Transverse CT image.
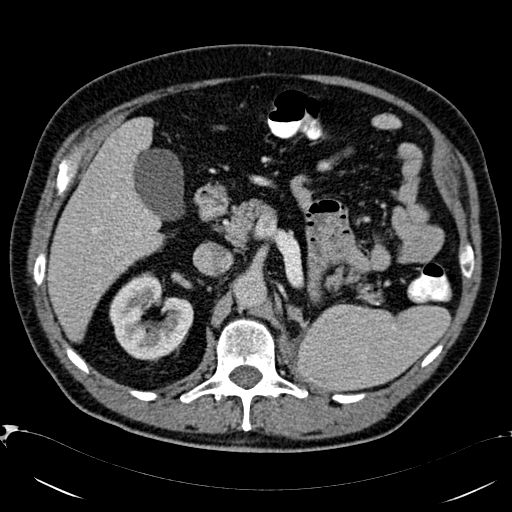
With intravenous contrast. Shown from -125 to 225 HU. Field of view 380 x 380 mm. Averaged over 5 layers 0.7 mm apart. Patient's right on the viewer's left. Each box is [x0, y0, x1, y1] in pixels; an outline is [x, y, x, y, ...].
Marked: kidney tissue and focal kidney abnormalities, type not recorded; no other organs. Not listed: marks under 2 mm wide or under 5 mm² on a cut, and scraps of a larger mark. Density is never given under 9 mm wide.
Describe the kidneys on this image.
Right kidney [108, 272, 196, 362]. The left renal fossa holds no kidney.
No focal abnormality is marked in the right kidney on this image.